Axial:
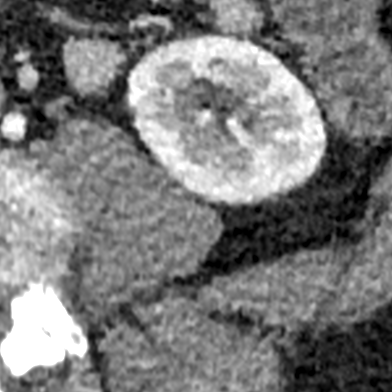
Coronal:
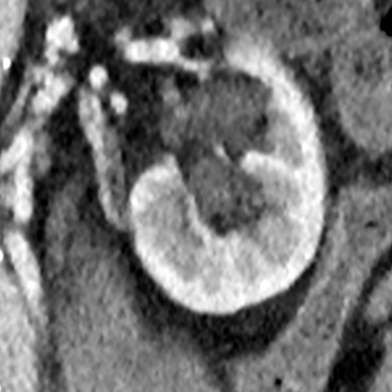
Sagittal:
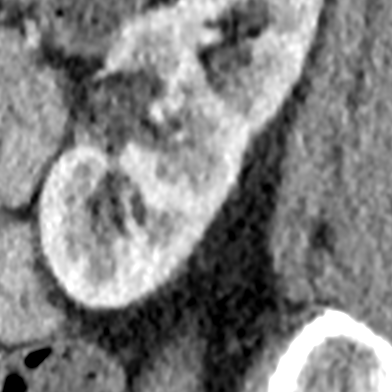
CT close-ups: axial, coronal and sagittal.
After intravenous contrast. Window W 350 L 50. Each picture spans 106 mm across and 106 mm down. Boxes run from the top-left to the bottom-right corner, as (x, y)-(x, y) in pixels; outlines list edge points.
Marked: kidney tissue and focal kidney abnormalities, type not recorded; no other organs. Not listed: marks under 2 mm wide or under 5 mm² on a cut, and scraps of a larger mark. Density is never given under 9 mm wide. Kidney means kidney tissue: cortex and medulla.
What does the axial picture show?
The left renal parenchyma is at (123, 32)-(328, 206), cut through its lower pole.
No lesion is recorded in the left kidney on this cut.
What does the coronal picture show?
Left kidney tissue: (126, 40)-(329, 320).
No focal abnormality is marked in the left kidney on this image.
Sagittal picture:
Left kidney (34, 0)-(328, 314) (partly outside the picture).
No lesion is recorded in the left kidney on this cut.